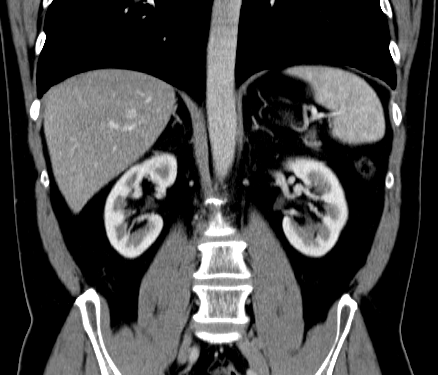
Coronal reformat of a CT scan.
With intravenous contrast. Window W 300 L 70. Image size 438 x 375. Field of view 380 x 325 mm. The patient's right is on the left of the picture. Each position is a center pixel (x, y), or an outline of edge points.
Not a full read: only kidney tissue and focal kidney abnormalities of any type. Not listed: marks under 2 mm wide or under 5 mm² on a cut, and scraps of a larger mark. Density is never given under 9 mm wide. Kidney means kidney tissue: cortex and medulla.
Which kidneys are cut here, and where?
Right kidney tissue: outline (161, 153) (170, 153) (175, 156) (177, 161) (177, 175) (175, 181) (169, 187) (160, 188) (150, 180) (149, 175) (146, 175) (141, 183) (132, 191) (133, 194) (125, 200) (127, 206) (124, 213) (128, 224) (127, 230) (129, 232) (133, 232) (137, 228) (142, 229) (148, 220) (153, 216) (160, 216) (162, 218) (162, 230) (155, 241) (143, 254) (133, 259) (125, 258) (119, 254) (112, 246) (106, 233) (104, 217) (105, 206) (109, 193) (119, 178) (131, 167) (140, 164) (143, 161). Left kidney tissue: outline (296, 158) (311, 158) (325, 163) (335, 174) (344, 190) (344, 196) (348, 207) (348, 217) (346, 224) (342, 228) (336, 244) (321, 258) (311, 258) (309, 256) (302, 254) (290, 244) (282, 227) (284, 216) (292, 216) (298, 224) (304, 225) (319, 222) (325, 212) (325, 205) (320, 197) (314, 192) (314, 189) (312, 187) (304, 185) (303, 182) (295, 175) (294, 172) (287, 169) (285, 166) (285, 161).
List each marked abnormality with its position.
No focal lesion is recorded in either kidney on this cut.